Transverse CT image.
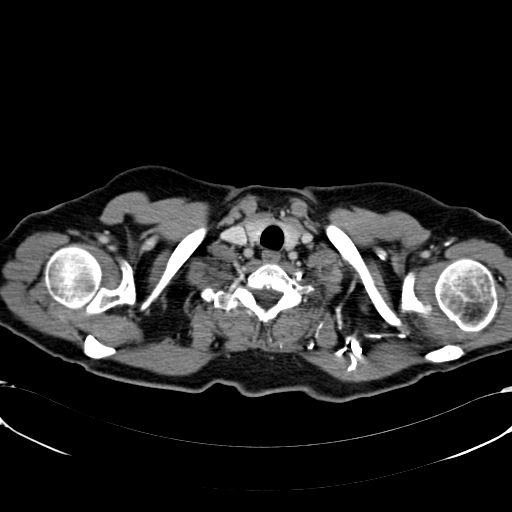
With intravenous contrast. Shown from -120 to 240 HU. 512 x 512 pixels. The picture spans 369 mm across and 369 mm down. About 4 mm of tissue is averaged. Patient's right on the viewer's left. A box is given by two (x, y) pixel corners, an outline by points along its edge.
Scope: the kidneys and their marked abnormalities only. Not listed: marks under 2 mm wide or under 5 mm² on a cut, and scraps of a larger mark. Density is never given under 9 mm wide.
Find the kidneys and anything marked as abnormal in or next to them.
No kidney is on this slice, which lies roughly 25 cm above the level of the kidneys.